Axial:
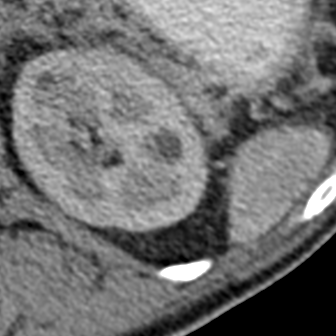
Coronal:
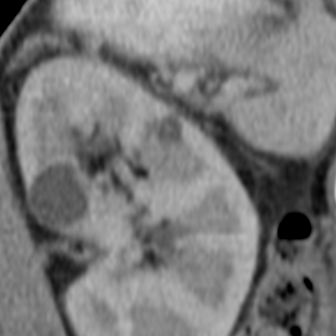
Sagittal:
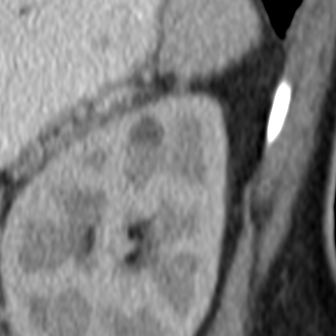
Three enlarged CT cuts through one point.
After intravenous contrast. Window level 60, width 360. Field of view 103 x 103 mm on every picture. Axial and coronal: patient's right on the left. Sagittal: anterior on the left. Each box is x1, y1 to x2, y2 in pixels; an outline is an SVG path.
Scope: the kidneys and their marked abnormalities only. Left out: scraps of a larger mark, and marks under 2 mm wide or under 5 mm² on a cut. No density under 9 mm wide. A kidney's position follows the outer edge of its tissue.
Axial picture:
Left kidney tissue: x1=8 y1=44 x2=212 y2=235, at the level of its upper third.
| Finding and side | Description | Size on this cut | Attenuation | Position |
|---|---|---|---|---|
| lesion, left kidney | lateral part | 12 x 11 mm | average density 15 HU, near water density | x1=144 y1=128 x2=185 y2=166 |
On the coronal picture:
Left kidney tissue: outline M56 58L94 59L119 69L133 82L159 97L172 108L168 116L161 121L152 122L147 128V133L154 137L164 150L179 151L182 148V122L183 120L189 121L223 154L244 187L254 208L259 226V238L250 285L231 324L228 335H80L67 316L64 306L65 294L69 285L86 273L94 259L103 255L93 240L64 232L65 226L81 217L86 207L85 195L74 176L72 168L69 166H51L37 178L33 188L28 189L18 159L16 135V109L26 80L34 69Z (cut off by the picture's edge).
| Finding and side | Description | Size on this cut | Attenuation | Position |
|---|---|---|---|---|
| lesion, left kidney | medial part | 20 x 18 mm | - | x1=25 y1=163 x2=88 y2=231 |
| lesion, left kidney | lateral part | 13 x 11 mm | - | x1=144 y1=111 x2=185 y2=153 |
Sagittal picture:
The left renal parenchyma is at x1=0 y1=92 x2=232 y2=335 (cut off by the picture's edge).
| Finding and side | Description | Size on this cut | Attenuation | Position |
|---|---|---|---|---|
| lesion, left kidney | - | 11 x 11 mm | - | x1=128 y1=113 x2=165 y2=153 |
The lesion at x1=144 y1=128 x2=185 y2=166 (axial), x1=144 y1=111 x2=185 y2=153 (coronal) and x1=128 y1=113 x2=165 y2=153 (sagittal) is one and the same: left kidney, lateral part, at the junction of the middle third and upper third, transverse 11 mm, AP 10 mm, craniocaudal 12 mm.